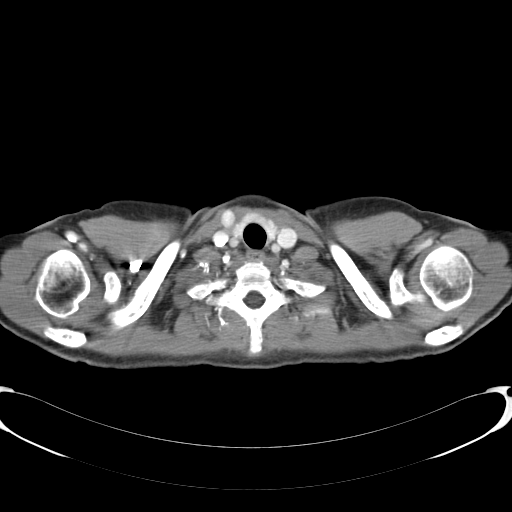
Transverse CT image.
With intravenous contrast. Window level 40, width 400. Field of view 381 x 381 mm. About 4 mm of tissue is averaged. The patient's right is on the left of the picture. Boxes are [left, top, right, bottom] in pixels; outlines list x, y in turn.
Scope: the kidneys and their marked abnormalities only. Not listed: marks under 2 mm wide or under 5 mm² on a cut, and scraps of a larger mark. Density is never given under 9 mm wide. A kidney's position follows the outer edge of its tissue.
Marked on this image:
This slice is roughly 26 cm above the level of the kidneys and shows no kidney.